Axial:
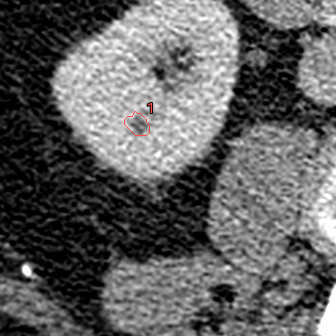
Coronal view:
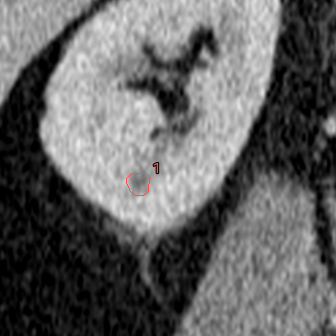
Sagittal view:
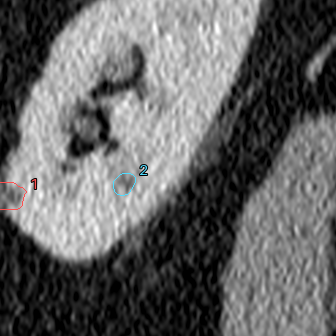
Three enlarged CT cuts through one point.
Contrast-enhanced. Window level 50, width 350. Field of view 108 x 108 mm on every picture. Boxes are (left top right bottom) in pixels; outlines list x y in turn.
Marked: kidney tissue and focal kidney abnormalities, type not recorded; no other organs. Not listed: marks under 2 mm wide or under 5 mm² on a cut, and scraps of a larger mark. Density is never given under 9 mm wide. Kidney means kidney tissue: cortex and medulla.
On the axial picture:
The right renal parenchyma is at (51 0 244 182), cut through its lower pole.
1. Lesion of the right kidney, posterior part, 8 mm.
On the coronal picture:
Right kidney (35 0 284 237) (partly outside the picture).
1. Lesion of the right kidney, 7 mm.
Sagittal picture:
Right kidney (3 0 263 263) (cut off by the picture's edge).
1. Right renal lesion, partly outside the picture.
2. Lesion of the right kidney, 7 mm.
The lesion at (124 111 150 136) (axial), (126 173 151 196) (coronal) and (113 173 136 196) (sagittal) is one and the same: right kidney, posterior part, at the junction of the lower pole and mid portion, 7 mm wide, 7 mm deep and 6 mm tall on these cuts.